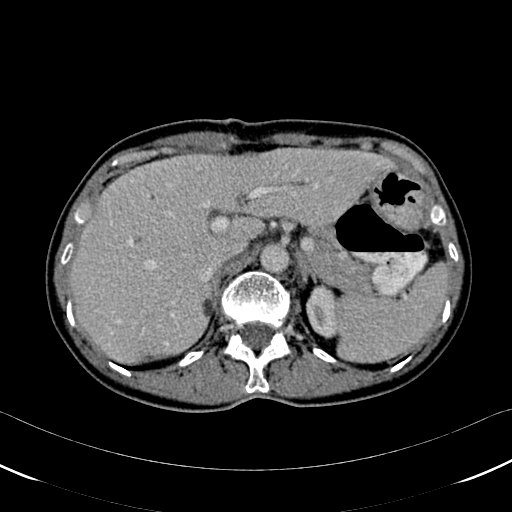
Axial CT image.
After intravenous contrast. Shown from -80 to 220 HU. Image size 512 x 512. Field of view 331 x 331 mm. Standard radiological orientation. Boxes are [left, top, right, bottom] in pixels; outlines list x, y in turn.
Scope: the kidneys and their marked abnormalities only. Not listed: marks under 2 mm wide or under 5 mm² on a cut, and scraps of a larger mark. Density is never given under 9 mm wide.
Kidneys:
The right kidney is not seen on this cut. Left kidney [305, 287, 338, 338]; the slice crosses its upper pole.
No focal abnormality is recorded in the left kidney on this cut.